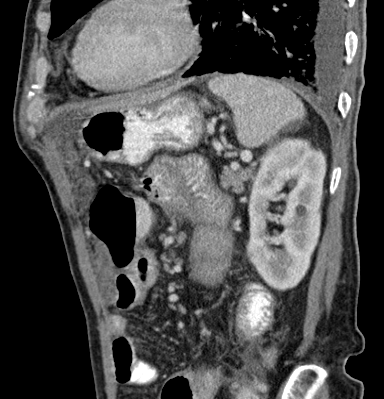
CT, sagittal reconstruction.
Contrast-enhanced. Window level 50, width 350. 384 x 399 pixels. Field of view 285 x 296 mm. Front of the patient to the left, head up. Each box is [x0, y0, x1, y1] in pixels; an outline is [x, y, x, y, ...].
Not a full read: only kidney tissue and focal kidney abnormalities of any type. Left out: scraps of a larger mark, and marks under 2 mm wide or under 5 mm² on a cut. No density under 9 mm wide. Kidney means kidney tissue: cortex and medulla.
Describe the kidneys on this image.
The left renal parenchyma is at [245, 135, 328, 293].
Abnormality of the left kidney, at [271, 145, 281, 151]; only its edge is cut here. Left renal abnormality, posterior interpolar region, at [294, 209, 307, 217].